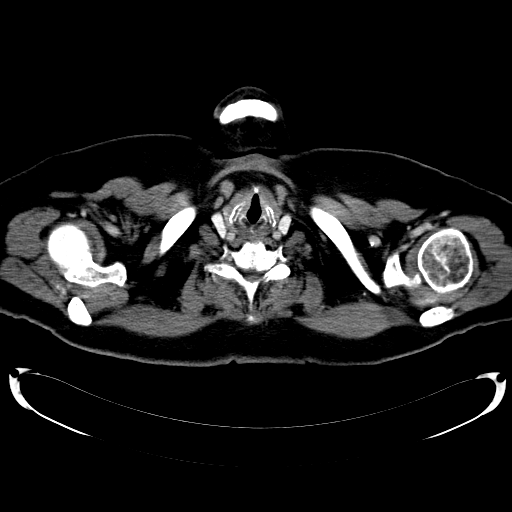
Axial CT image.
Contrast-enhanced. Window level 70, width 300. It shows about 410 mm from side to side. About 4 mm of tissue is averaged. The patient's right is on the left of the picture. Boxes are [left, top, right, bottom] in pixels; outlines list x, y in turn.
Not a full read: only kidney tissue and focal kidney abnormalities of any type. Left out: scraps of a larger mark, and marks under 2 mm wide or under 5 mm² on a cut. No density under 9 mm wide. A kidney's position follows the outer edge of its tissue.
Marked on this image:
This slice is about 33 cm above the level of the kidney and shows no kidney.